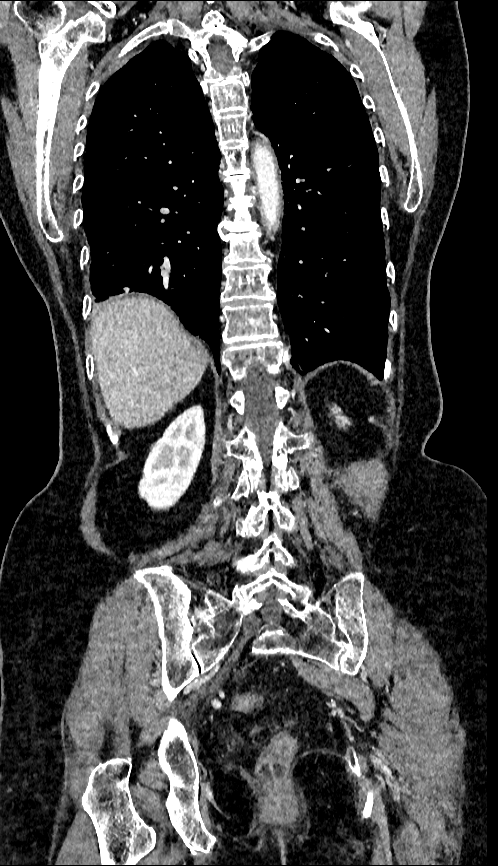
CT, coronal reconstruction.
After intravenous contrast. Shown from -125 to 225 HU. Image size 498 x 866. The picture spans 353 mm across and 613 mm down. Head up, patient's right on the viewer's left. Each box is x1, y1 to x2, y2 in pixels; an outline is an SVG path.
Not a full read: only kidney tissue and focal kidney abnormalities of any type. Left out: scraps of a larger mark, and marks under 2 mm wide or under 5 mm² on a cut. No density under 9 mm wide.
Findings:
Right kidney tissue: outline M194 406H199L202 408V413L206 424L205 444L202 450V458L198 465L197 472L192 480L189 482L181 497L176 503L169 507L152 506L146 500L145 497L138 492L141 488L140 482L142 480L145 464L150 455V447L153 448L155 446L156 441L163 435L165 429L176 418L185 410L190 409Z. Left kidney tissue: outline M333 406H338L344 414L350 418V423L347 428H340L336 425L332 415V407Z.
Focal abnormality of the right kidney, at x1=150 y1=443 x2=157 y2=449; only its edge is cut here.
The left kidney shows no marked focal abnormality here.